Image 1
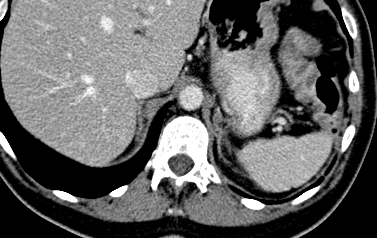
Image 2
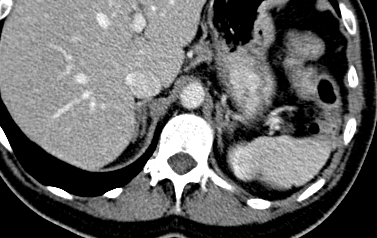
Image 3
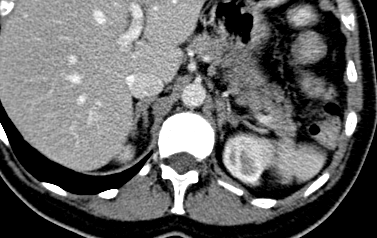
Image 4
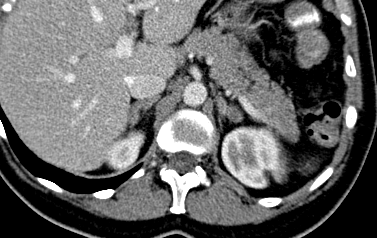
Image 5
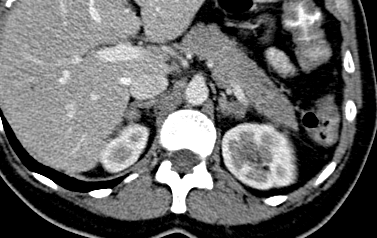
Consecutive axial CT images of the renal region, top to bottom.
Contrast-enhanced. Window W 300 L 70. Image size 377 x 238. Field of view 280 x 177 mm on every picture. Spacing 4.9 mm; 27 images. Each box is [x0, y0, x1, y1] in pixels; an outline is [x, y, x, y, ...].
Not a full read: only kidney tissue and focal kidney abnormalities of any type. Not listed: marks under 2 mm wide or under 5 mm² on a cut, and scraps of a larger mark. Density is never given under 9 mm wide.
The left kidney comes into view on image 2. Right kidney: first seen on image 3. On image 3, right kidney [118, 145, 135, 163] and left kidney [222, 133, 268, 186]. Images 1 to 5: no lesion recorded.
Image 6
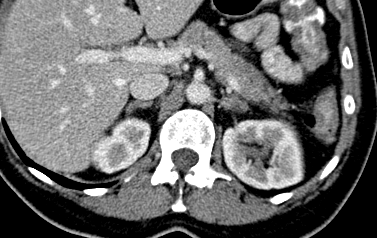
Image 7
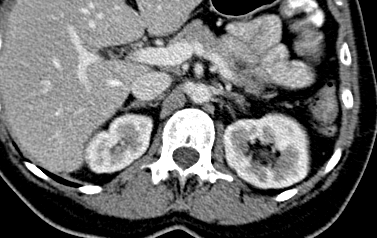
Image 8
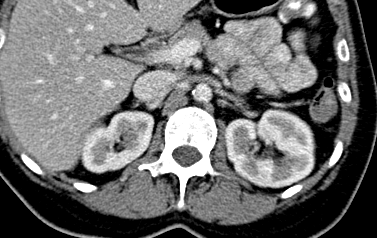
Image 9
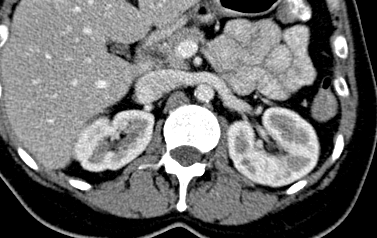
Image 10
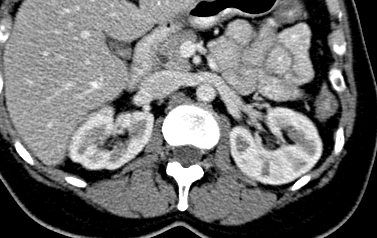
Image 10: right kidney [69, 105, 155, 171] and left kidney [228, 105, 324, 186]. No lesion is marked on images 6 to 10.
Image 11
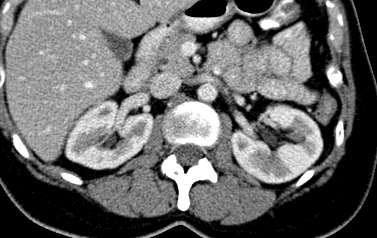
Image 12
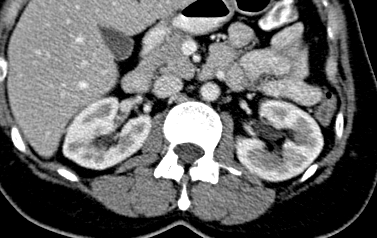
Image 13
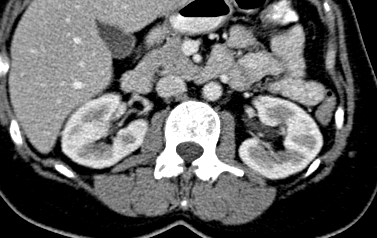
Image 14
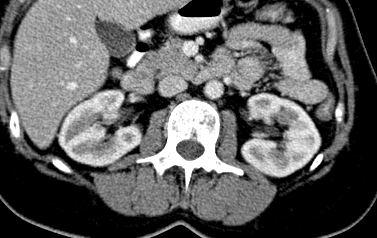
On image 14, right kidney [58, 88, 143, 169] and left kidney [240, 91, 322, 179]. Images 11 to 14: no lesion recorded.
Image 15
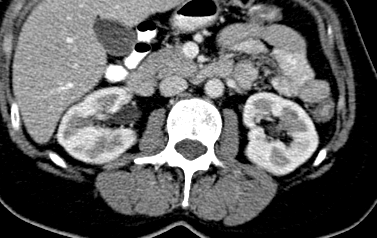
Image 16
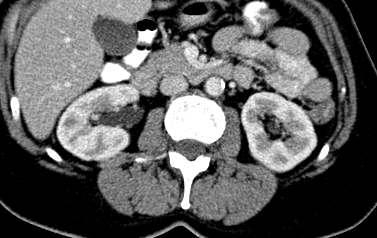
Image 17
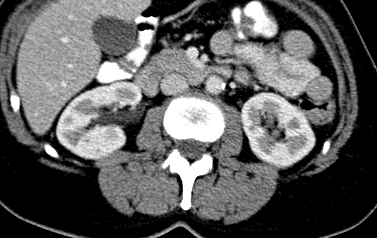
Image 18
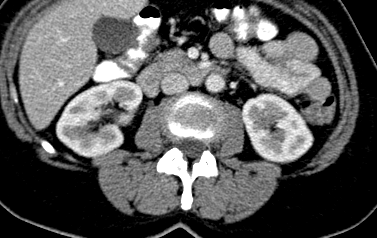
On image 18, right kidney [54, 79, 144, 158] and left kidney [240, 92, 314, 164]. No lesion is marked on images 15 to 18.
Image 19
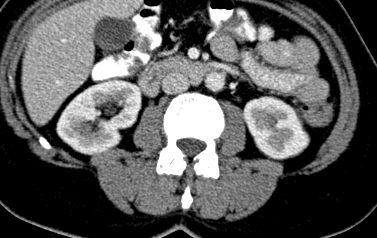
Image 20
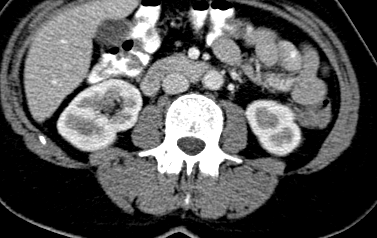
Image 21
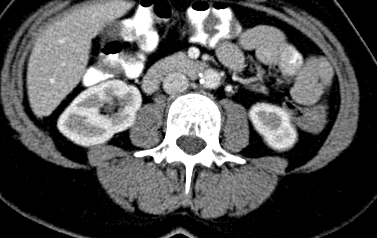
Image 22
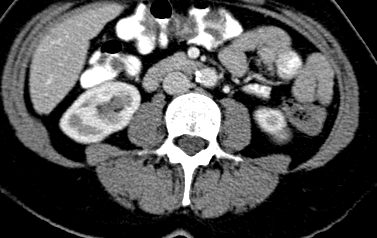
On image 22, right kidney [58, 80, 142, 144] and left kidney [253, 107, 288, 140]. No lesion is marked on images 19 to 22. Left kidney: last seen on image 22.
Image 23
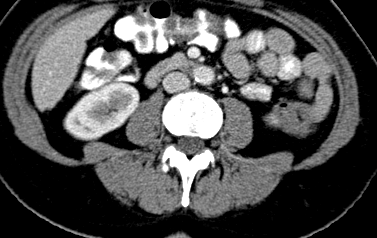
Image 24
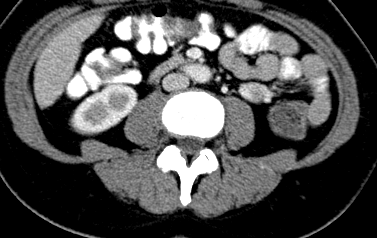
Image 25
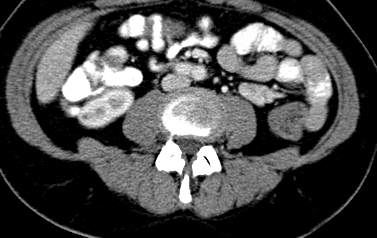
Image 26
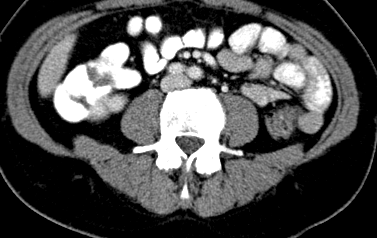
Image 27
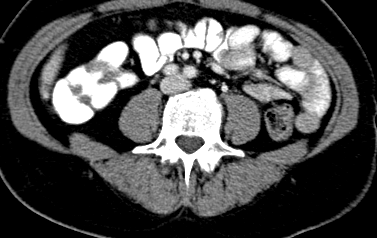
Image 24: right kidney [69, 84, 138, 136]. Images 23 to 27: no lesion recorded. Right kidney: last seen on image 26.
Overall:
The right kidney measures about 12.5 cm from pole to pole (tissue volume about 180 mL), with no marked lesions.
Left kidney: about 11.5 cm long, about 180 mL of kidney tissue, no marked lesions.